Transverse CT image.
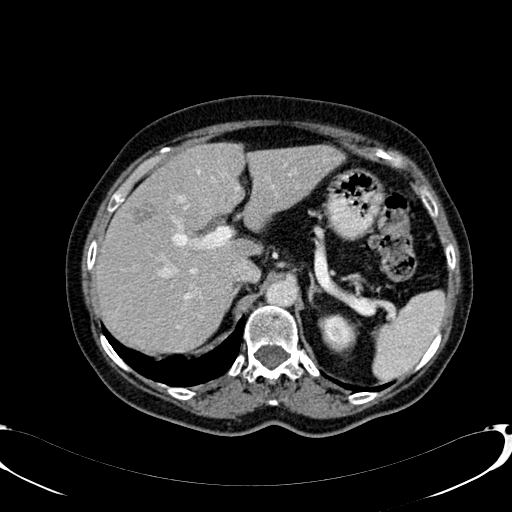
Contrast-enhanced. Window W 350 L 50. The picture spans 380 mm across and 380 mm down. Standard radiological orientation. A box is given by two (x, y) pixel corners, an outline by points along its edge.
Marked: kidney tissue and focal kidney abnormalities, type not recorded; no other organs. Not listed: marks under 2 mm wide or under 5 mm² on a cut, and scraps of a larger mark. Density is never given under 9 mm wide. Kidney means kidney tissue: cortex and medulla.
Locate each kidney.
The right kidney is not seen on this cut. Left kidney (319, 313)-(356, 352), cut through its upper pole.
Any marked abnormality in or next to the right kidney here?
No.
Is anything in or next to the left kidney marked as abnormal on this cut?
No. No focal abnormality is marked in the left kidney on this image.